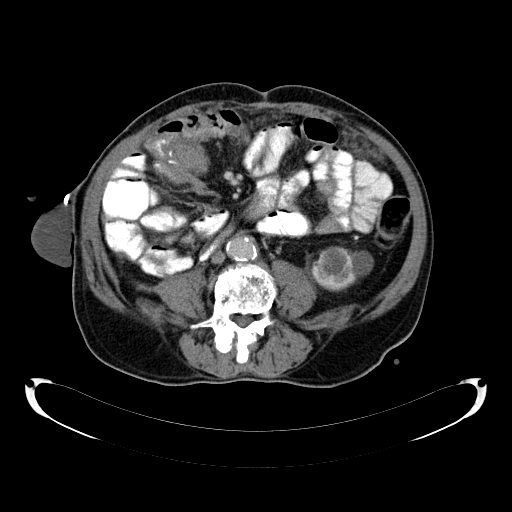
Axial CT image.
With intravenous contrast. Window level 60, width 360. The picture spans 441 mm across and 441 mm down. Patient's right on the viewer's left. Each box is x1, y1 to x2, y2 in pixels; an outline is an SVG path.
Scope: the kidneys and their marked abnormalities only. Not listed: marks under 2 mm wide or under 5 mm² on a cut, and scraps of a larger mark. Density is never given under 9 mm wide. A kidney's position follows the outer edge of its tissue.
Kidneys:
No right kidney on this image. Left kidney tissue: outline M337 246L344 247L349 250L348 253L352 261L353 272L358 280L354 284L343 290L330 291L320 287L316 283L313 277L312 265L318 254L324 251V261L327 269L333 274L338 275L343 274L347 270V258L339 249H336Z; the slice crosses its lower pole.
| Finding and side | Description | Size on this cut | Attenuation | Position |
|---|---|---|---|---|
| lesion, left kidney | - | 25 by 20 mm | attenuation near 25 HU, darker than the nearby kidney tissue (about 75 HU) | x1=323 y1=248 x2=348 y2=276 |
| lesion, left kidney | lateral part | 26 by 21 mm | mean about 15 HU, close to water in density | x1=347 y1=250 x2=375 y2=279 |